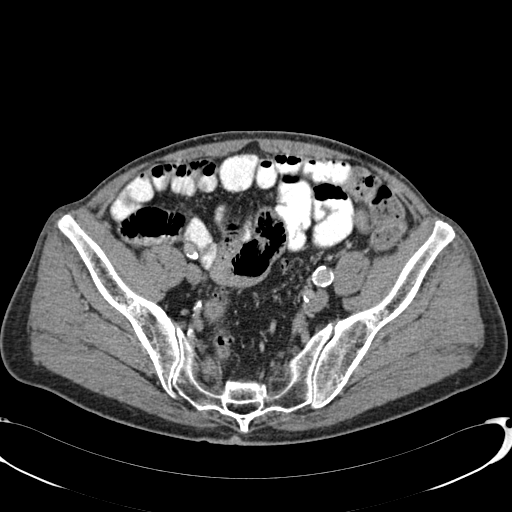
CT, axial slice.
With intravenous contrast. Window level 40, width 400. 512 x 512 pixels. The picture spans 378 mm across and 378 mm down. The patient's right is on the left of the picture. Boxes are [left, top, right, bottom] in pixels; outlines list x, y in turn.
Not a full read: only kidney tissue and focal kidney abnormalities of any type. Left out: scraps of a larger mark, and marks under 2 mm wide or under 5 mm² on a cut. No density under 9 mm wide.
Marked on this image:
The slice lies below the level of the kidneys, by about 7 cm; no kidney tissue is cut.